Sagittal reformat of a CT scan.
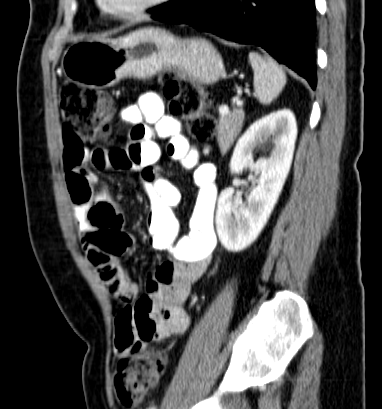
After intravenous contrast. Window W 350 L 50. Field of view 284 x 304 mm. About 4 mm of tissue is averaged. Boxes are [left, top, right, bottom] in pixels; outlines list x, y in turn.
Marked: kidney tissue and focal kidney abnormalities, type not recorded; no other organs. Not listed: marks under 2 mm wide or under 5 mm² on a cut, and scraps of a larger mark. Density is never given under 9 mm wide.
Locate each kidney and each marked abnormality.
Left kidney tissue: [213, 107, 300, 254].
The left kidney shows no marked focal lesion here.